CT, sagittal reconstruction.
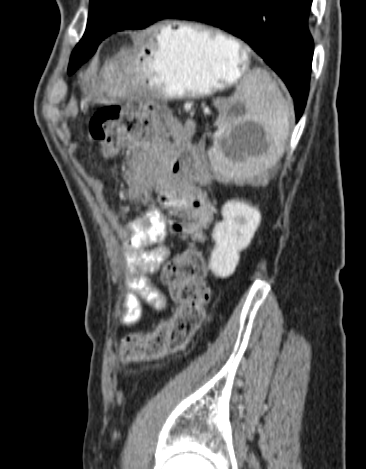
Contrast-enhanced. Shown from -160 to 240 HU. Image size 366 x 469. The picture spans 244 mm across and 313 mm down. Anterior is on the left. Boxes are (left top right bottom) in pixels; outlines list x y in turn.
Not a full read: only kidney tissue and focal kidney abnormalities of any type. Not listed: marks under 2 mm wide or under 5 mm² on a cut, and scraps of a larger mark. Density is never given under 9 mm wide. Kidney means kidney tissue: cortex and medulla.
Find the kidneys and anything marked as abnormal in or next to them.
Left kidney tissue: (206 198 263 278).
No abnormality is recorded in the left kidney on this cut.